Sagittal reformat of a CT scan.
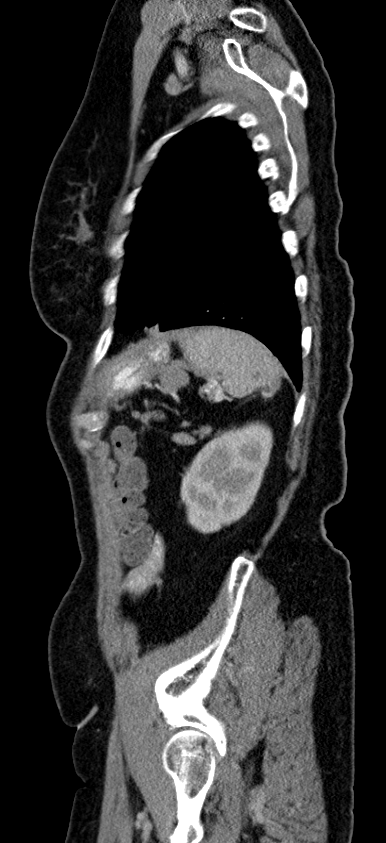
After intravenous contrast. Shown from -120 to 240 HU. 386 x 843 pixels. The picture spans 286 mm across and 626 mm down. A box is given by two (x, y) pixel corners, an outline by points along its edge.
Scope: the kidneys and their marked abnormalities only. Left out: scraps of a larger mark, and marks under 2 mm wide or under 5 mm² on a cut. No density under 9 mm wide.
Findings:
Left kidney (180, 422)-(274, 535).
The left kidney shows no marked abnormality here.